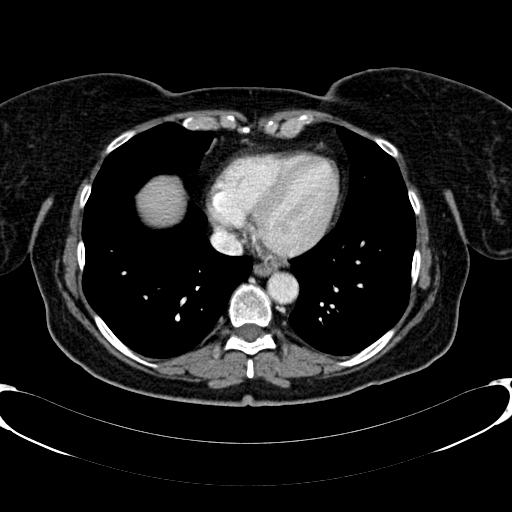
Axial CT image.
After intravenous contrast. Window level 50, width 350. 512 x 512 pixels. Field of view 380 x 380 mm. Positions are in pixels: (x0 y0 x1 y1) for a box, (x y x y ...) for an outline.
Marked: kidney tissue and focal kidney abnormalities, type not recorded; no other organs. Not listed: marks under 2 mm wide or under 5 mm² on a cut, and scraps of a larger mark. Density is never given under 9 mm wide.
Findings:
This slice is roughly 9 cm above the level of the kidney and shows no kidney.